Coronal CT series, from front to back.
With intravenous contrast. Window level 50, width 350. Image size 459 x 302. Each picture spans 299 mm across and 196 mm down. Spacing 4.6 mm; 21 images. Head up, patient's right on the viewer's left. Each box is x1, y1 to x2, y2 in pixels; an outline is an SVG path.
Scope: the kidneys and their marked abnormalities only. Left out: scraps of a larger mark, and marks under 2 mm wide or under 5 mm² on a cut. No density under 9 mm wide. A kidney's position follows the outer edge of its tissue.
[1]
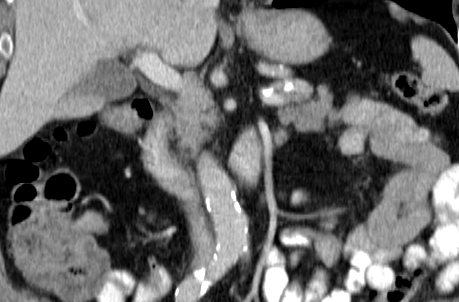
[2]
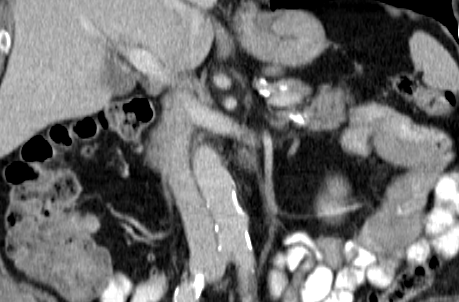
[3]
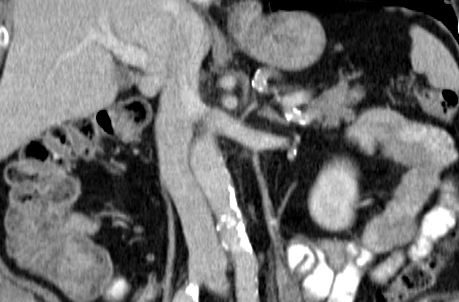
The left kidney comes into view on image 2. Image 2: left kidney x1=314 y1=176 x2=350 y2=223. No focal lesion is marked on images 1 to 3.
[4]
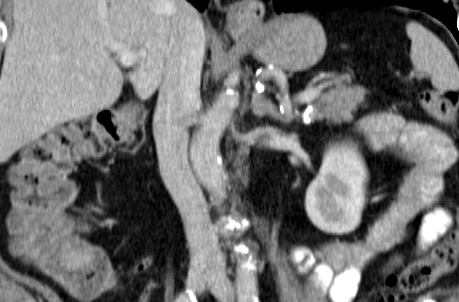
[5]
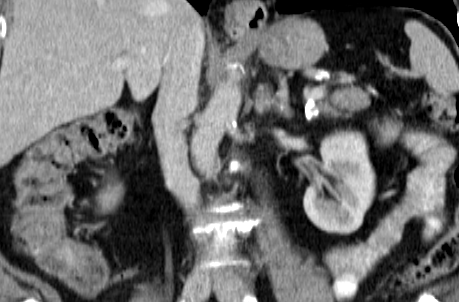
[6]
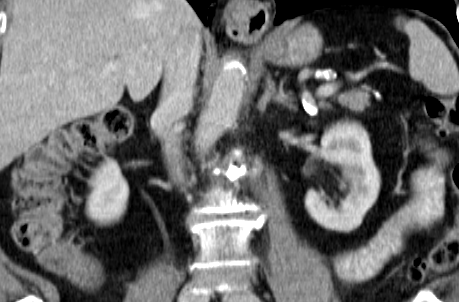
Right kidney: first seen on image 5. Image 6: right kidney x1=85 y1=157 x2=130 y2=227 and left kidney x1=303 y1=119 x2=382 y2=235. Images 4 to 6: no focal lesion recorded.
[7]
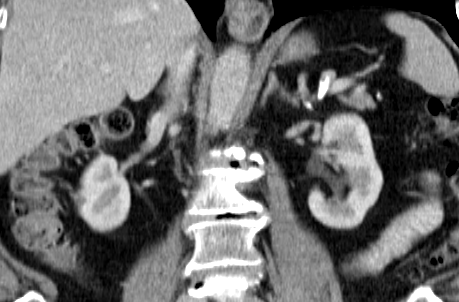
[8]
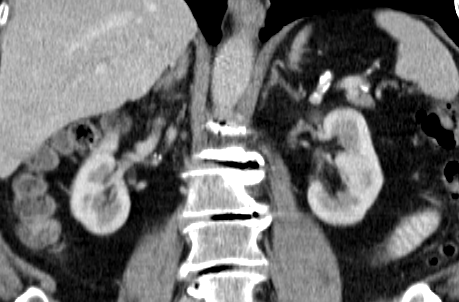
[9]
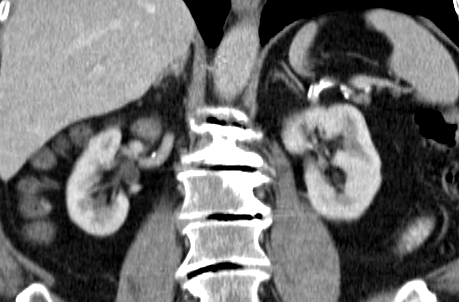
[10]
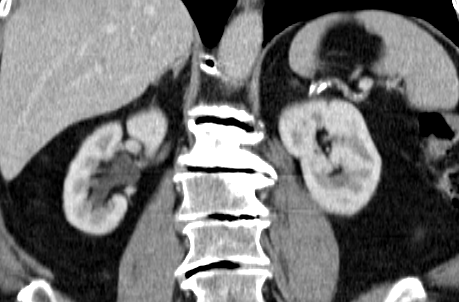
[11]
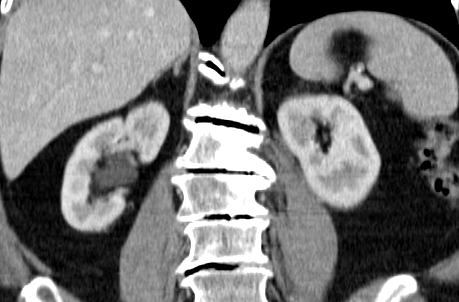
On image 11, right kidney x1=59 y1=100 x2=172 y2=234 and left kidney x1=276 y1=93 x2=383 y2=210. Images 7 to 11: no focal lesion recorded.
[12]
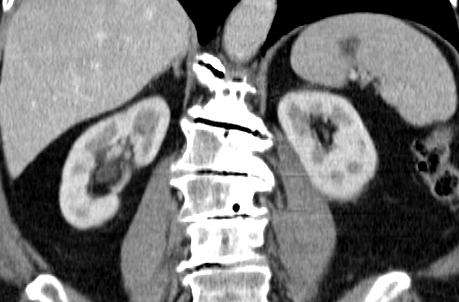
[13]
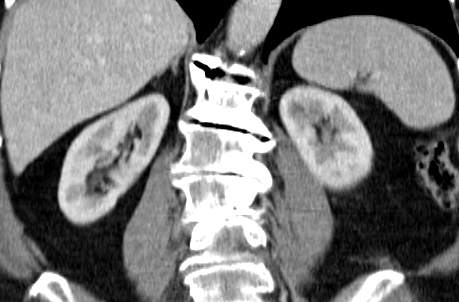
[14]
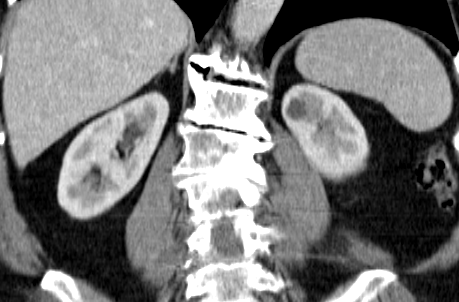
On image 14, right kidney x1=55 y1=88 x2=171 y2=221 and left kidney x1=280 y1=81 x2=370 y2=181. A focal lesion on the left continues beyond image 14.
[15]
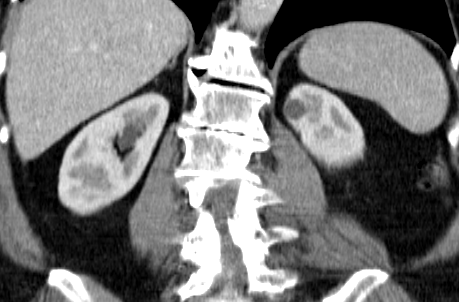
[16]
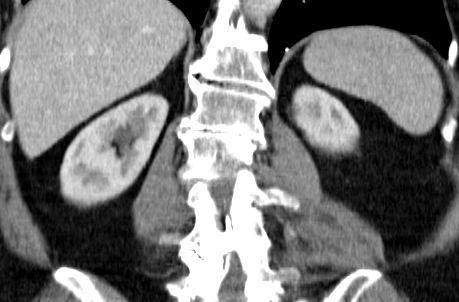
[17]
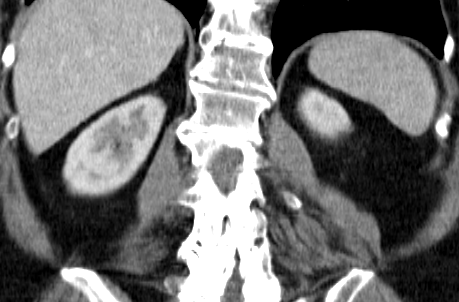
Image 15: right kidney x1=56 y1=90 x2=171 y2=217 and left kidney outline M300 83H312L320 88H324L339 97L344 102L358 121L363 131L364 152L362 157L355 162H350L348 164H344L338 167H329L315 157L305 147L300 135L290 121L300 118L305 112L304 104L301 100L289 98L292 90Z. 17 x 14 mm focal lesion of the left kidney, medial upper third, seen from image 13 to 16; on image 14 it is at outline M292 97H304L306 102V114L302 120L297 122L288 119L285 113V109L289 104Z; mean about 10 HU, hypodense to the adjacent parenchyma (110 HU).
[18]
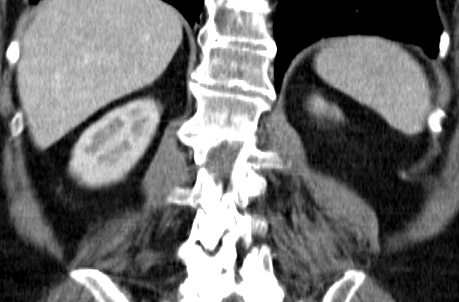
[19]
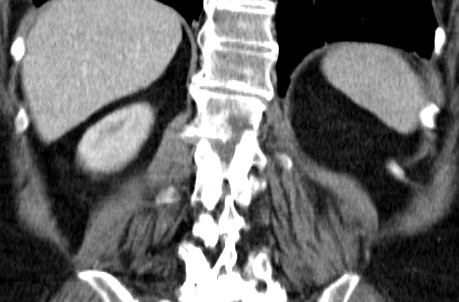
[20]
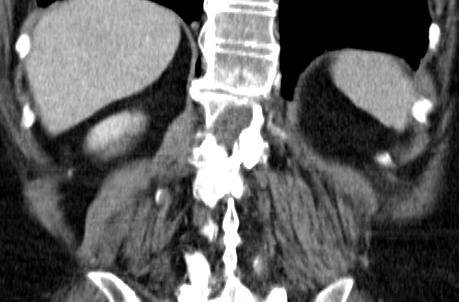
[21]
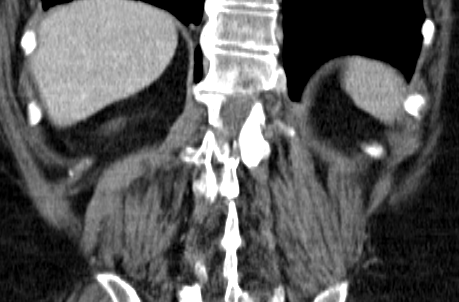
Image 19: right kidney x1=77 y1=102 x2=154 y2=174. No focal lesion is marked on images 18 to 21. Left kidney: last seen on image 18. Right kidney: last seen on image 20.
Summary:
The right kidney measures about 10.5 cm from pole to pole (tissue volume about 150 mL), with no marked focal lesions.
Left kidney: about 11.5 cm long, about 150 mL of kidney tissue, one marked focal lesion.